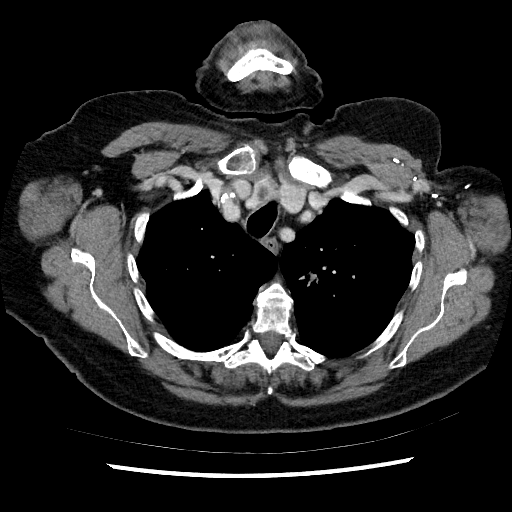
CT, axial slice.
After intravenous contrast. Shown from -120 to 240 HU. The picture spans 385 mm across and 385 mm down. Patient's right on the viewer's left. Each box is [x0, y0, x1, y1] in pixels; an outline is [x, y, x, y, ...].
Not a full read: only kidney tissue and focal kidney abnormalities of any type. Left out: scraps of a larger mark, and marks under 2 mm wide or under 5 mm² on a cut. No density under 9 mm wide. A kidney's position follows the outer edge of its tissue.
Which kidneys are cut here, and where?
No kidney is on this slice, which lies roughly 16 cm above the level of the kidneys.
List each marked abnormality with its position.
None.